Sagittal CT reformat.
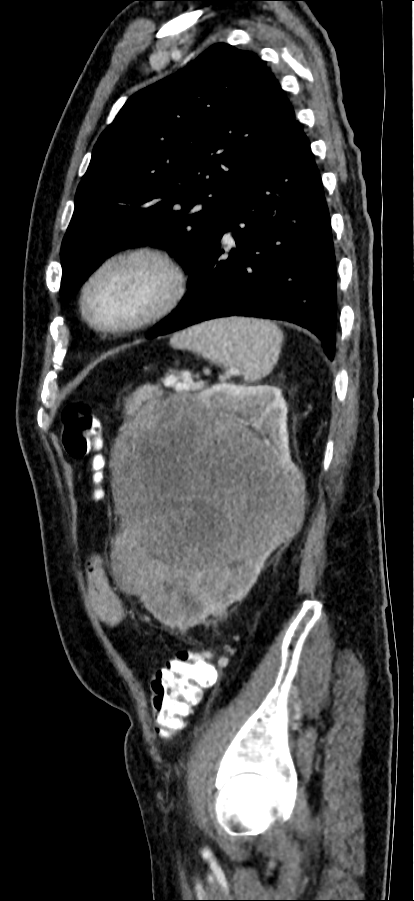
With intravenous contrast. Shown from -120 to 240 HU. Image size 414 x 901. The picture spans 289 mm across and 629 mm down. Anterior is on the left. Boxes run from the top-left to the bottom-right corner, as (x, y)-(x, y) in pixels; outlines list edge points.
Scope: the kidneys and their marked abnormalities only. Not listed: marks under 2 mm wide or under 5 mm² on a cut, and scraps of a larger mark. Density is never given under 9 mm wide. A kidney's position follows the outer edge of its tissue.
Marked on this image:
Left kidney tissue: outline (220, 383) (229, 383) (242, 387) (271, 385) (281, 388) (283, 396) (288, 403) (287, 432) (290, 444) (289, 454) (291, 463) (285, 463) (276, 453) (272, 452) (270, 445) (268, 443) (264, 442) (262, 439) (259, 439) (251, 430) (239, 422) (235, 422) (230, 414) (216, 410) (213, 408) (211, 404) (204, 403) (202, 401) (203, 400) (198, 397) (199, 392) (205, 392) (212, 386).
164 x 138 mm focal abnormality of the left kidney, outline (173, 392) (198, 392) (199, 397) (203, 398) (203, 401) (205, 403) (212, 404) (217, 410) (221, 410) (224, 413) (231, 414) (231, 416) (234, 418) (236, 422) (241, 422) (242, 424) (254, 431) (259, 438) (263, 439) (265, 442) (268, 442) (274, 453) (277, 453) (287, 463) (295, 464) (301, 470) (306, 483) (306, 506) (301, 530) (292, 538) (283, 541) (276, 548) (252, 588) (241, 599) (227, 607) (224, 611) (227, 613) (227, 616) (215, 617) (212, 615) (197, 624) (187, 627) (176, 627) (162, 623) (145, 605) (139, 601) (136, 596) (131, 595) (120, 589) (112, 573) (113, 541) (115, 535) (122, 529) (120, 514) (117, 510) (117, 504) (114, 499) (112, 472) (112, 455) (114, 449) (113, 445) (116, 442) (125, 425) (137, 412) (136, 409) (142, 407) (150, 400) (165, 399); about 55 HU inside.